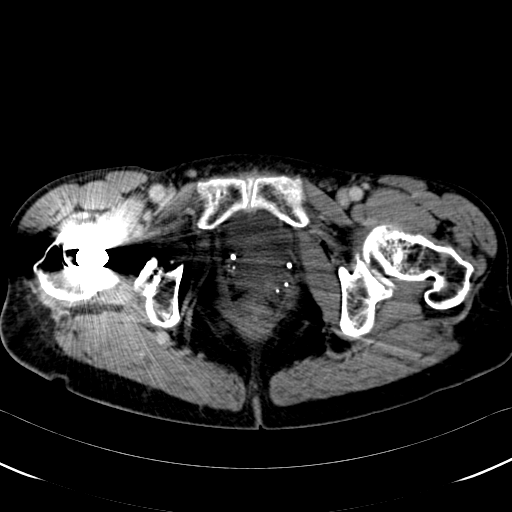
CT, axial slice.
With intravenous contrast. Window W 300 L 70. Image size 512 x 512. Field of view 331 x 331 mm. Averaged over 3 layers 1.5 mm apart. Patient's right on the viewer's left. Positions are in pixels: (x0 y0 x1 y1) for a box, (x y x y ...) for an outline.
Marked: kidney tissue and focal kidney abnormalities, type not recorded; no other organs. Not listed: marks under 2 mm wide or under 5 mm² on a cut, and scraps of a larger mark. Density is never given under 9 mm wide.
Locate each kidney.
The slice lies below the level of the kidneys, by about 12 cm; no kidney tissue is cut.
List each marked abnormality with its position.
None.